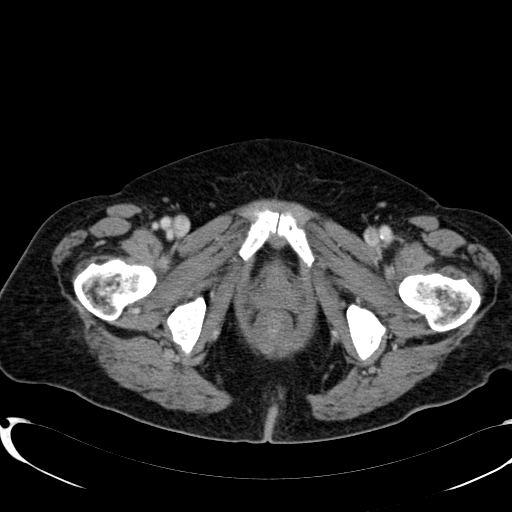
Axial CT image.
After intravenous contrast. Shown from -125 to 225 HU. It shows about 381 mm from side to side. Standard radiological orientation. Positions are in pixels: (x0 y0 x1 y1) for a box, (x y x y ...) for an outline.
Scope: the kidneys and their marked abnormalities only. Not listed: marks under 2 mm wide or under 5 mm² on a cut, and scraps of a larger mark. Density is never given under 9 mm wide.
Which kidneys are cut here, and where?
This slice is about 18 cm below the level of the kidneys and shows no kidney.
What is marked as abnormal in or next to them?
None.